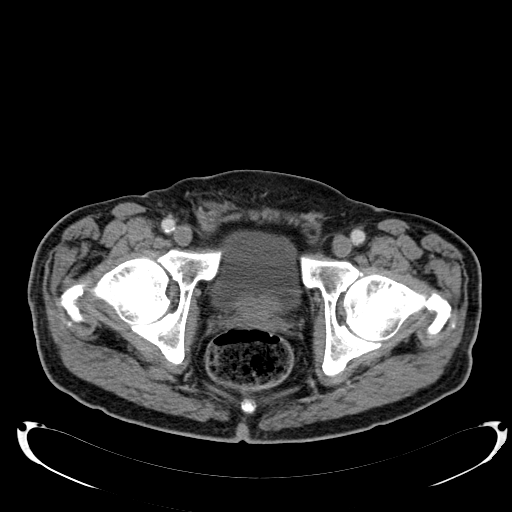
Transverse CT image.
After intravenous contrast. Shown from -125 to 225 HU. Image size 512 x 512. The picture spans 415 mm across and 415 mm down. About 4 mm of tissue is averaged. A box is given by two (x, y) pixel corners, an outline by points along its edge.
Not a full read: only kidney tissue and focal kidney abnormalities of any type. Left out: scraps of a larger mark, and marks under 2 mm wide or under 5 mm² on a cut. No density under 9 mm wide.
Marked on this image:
No kidney is on this slice, which lies roughly 17 cm below the level of the kidneys.